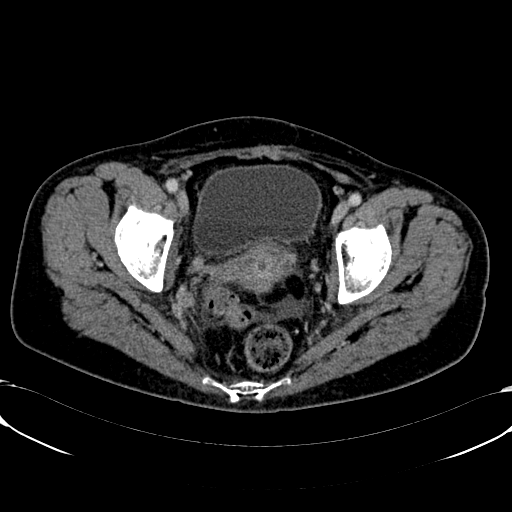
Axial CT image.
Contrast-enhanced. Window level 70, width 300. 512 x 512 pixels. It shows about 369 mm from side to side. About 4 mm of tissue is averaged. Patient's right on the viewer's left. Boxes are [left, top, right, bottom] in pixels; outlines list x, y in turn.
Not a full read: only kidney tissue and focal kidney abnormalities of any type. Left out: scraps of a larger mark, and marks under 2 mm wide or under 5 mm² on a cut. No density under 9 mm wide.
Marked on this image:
The slice lies below the level of the kidneys, by about 13 cm; no kidney tissue is cut.